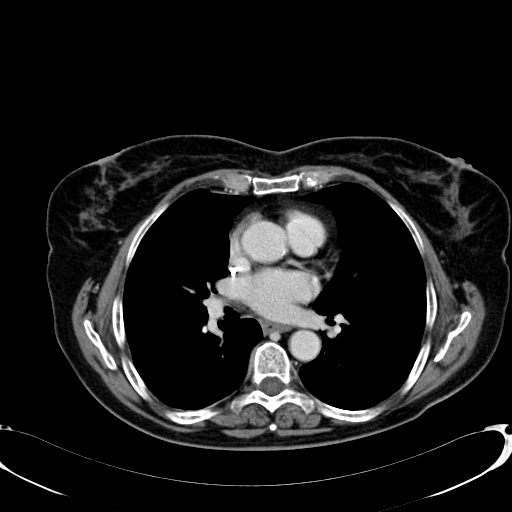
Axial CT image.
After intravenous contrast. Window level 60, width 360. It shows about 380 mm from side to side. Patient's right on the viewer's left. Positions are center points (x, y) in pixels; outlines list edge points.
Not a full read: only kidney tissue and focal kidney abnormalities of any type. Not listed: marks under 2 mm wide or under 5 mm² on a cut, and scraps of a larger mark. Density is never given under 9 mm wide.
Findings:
This slice is about 13 cm above the level of the kidneys and shows no kidney.